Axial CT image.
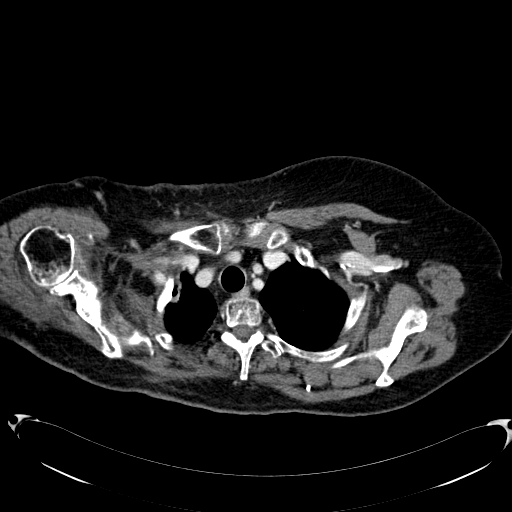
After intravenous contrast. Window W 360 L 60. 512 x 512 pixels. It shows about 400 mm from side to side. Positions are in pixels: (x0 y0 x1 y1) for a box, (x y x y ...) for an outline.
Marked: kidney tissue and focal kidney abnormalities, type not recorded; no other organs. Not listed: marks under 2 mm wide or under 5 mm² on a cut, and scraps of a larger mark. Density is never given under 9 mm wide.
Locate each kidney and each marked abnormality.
The slice lies above the level of the kidneys, by roughly 23 cm; no kidney tissue is cut.